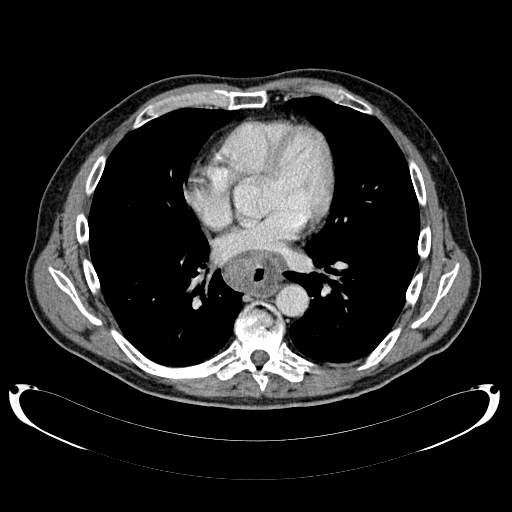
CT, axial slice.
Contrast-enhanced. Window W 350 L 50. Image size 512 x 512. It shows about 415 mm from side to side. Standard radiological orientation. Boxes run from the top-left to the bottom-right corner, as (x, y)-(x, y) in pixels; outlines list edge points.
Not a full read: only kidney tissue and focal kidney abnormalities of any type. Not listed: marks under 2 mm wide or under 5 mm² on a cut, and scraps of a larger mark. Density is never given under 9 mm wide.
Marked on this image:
The slice lies above the level of the kidneys, by roughly 11 cm; no kidney tissue is cut.